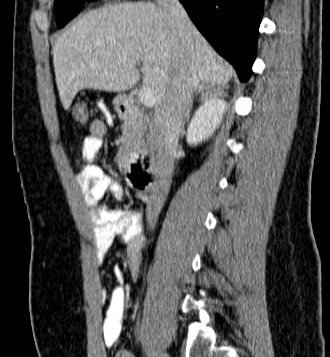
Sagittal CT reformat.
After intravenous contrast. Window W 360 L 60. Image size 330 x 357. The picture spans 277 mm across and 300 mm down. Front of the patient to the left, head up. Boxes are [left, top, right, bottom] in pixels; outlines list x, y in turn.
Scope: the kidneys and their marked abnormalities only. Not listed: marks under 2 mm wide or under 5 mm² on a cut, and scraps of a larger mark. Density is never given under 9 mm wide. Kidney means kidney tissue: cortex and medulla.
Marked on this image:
Right kidney tissue: [185, 96, 228, 145].
No focal abnormality is marked in the right kidney on this image.